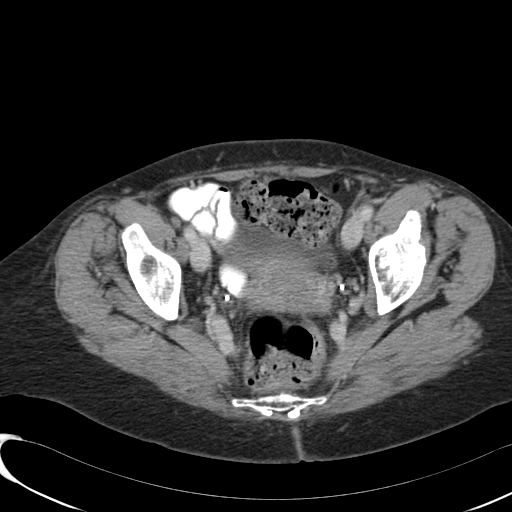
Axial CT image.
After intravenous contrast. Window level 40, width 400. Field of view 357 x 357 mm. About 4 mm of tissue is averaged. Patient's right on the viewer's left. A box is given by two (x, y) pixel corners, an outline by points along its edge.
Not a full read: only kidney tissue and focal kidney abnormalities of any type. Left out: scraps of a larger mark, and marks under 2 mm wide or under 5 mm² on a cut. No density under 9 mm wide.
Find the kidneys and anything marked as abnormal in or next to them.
No kidney is on this slice, which lies roughly 13 cm below the level of the kidneys.